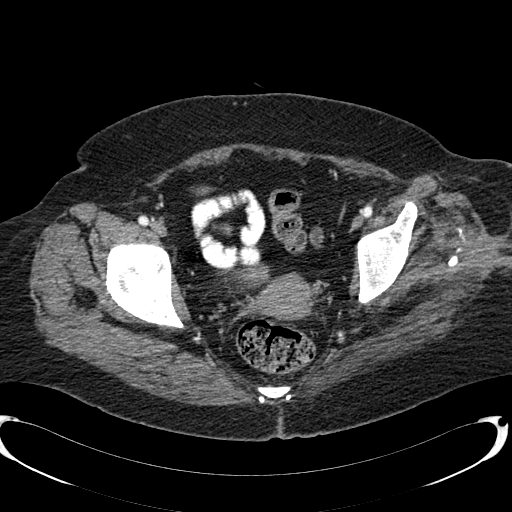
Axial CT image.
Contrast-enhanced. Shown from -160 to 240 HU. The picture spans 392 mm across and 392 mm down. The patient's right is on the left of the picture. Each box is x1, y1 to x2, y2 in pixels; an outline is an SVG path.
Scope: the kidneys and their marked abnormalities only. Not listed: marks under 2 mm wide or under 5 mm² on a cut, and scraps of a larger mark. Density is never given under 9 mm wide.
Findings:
No kidney is on this slice, which lies roughly 17 cm below the level of the kidneys.